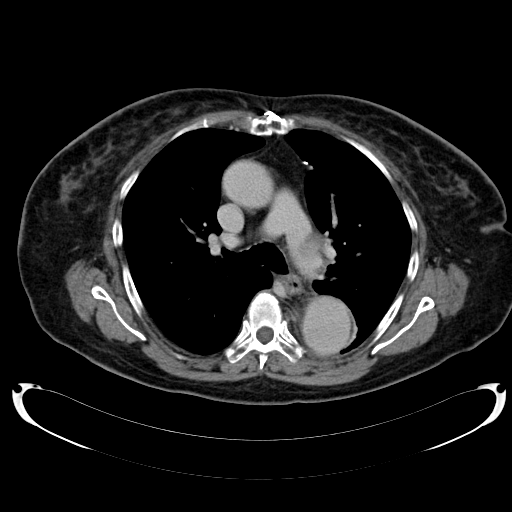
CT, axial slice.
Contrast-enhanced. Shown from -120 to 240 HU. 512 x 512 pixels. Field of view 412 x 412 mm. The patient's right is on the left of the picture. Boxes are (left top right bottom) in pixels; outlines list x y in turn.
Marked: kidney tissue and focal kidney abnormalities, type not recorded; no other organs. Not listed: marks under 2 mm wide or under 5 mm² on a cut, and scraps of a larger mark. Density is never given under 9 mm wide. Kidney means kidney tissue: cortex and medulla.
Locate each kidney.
The slice lies above the level of the kidneys, by about 16 cm; no kidney tissue is cut.
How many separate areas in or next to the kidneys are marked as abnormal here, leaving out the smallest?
None.